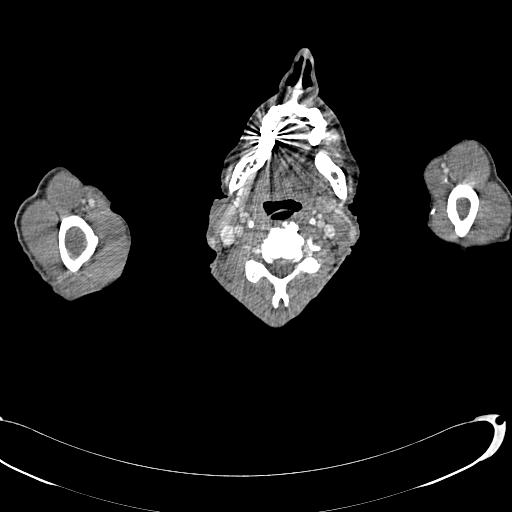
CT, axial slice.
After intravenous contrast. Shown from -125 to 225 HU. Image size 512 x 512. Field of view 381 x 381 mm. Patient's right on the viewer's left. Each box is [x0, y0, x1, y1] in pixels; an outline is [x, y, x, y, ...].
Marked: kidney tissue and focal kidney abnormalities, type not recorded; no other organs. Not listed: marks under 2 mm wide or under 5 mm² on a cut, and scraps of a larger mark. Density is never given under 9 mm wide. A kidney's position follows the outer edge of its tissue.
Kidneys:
The slice lies above the level of the kidney, by about 39 cm; no kidney tissue is cut.